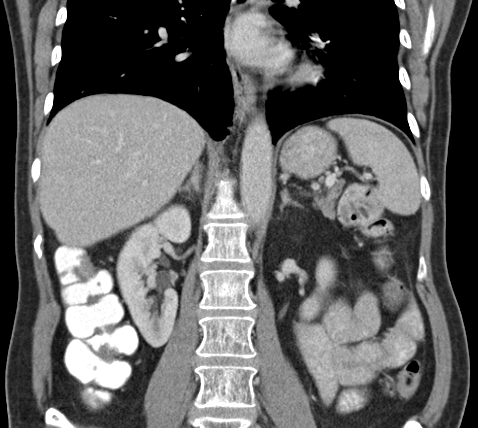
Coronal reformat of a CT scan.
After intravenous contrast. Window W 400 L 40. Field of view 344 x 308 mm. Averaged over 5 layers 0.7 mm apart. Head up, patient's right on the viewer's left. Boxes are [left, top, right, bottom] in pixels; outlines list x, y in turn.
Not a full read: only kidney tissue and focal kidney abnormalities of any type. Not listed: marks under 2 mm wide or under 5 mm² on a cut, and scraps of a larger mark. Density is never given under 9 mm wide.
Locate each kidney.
Right kidney tissue: [115, 204, 193, 350]. Left kidney [299, 256, 338, 322].
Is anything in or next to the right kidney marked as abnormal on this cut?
None to list on this cut.
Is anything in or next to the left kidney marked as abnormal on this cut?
None to list on this cut.